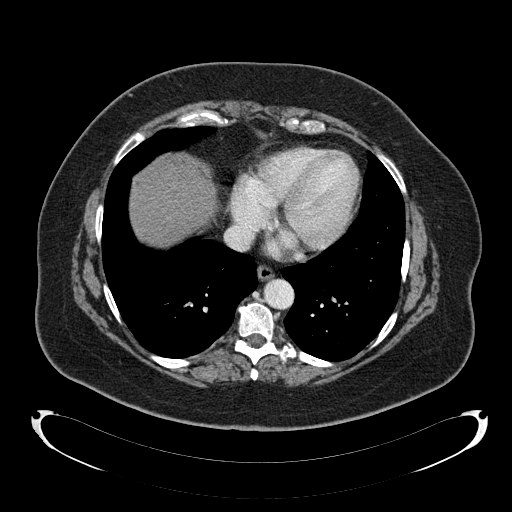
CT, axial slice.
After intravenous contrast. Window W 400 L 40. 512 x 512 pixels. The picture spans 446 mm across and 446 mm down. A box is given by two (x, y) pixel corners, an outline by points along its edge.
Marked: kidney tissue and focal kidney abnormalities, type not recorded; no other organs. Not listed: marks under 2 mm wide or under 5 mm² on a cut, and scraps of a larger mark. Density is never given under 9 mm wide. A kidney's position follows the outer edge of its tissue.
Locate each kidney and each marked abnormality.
The slice lies above the level of the kidneys, by about 9 cm; no kidney tissue is cut.